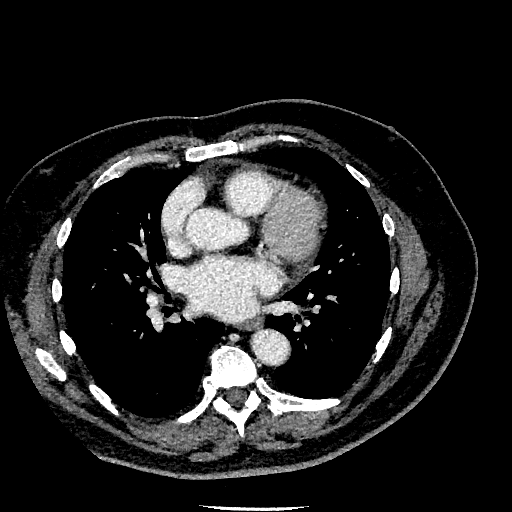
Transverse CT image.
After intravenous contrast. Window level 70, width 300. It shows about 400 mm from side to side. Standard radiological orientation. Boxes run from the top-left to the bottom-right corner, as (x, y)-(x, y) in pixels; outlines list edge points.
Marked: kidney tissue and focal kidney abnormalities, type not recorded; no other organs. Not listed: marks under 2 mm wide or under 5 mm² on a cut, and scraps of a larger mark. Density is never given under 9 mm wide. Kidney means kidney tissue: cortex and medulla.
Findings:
The slice lies above the level of the kidney, by about 9 cm; no kidney tissue is cut.